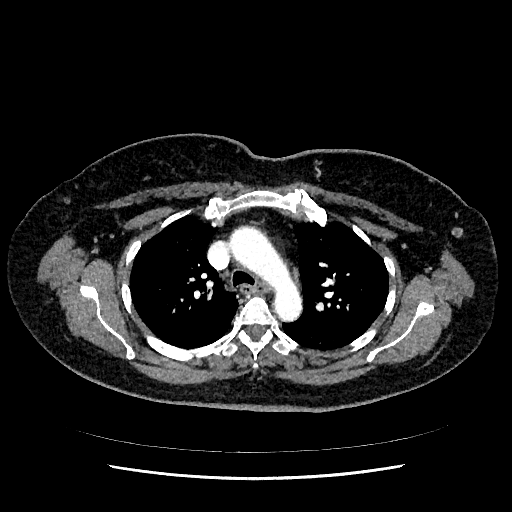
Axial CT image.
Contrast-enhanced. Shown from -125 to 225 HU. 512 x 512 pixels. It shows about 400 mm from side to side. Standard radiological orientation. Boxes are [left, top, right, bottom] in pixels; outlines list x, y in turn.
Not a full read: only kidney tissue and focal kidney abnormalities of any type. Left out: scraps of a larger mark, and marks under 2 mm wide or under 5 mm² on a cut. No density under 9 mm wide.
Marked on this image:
No kidney is on this slice, which lies roughly 16 cm above the level of the kidneys.